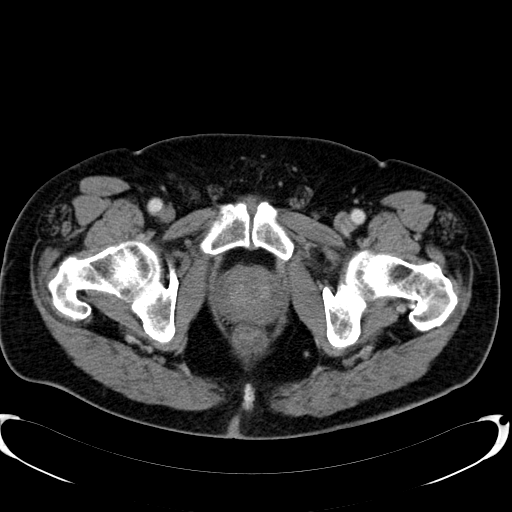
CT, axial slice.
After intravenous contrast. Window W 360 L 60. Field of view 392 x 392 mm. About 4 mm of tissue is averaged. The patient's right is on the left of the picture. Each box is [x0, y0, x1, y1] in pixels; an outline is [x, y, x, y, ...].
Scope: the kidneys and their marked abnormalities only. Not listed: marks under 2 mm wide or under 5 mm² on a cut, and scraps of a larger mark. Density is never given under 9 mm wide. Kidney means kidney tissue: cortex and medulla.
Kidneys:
No kidney is on this slice, which lies about 16 cm below the level of the kidneys.